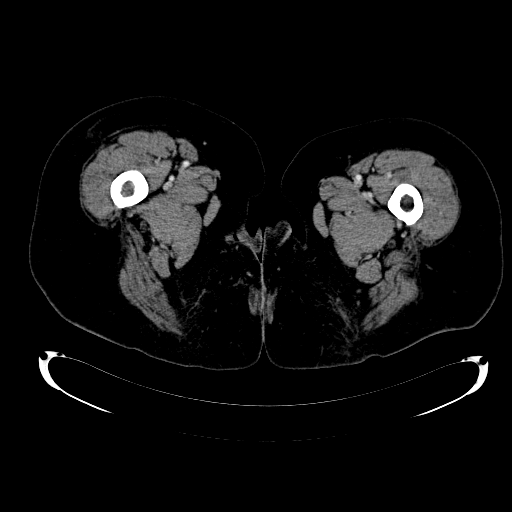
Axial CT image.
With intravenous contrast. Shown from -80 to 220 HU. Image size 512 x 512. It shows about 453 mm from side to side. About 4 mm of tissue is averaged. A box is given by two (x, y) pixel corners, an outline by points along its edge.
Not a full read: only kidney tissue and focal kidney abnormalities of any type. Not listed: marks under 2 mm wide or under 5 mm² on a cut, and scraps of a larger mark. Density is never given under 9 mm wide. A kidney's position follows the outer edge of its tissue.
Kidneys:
This slice is about 25 cm below the level of the kidneys and shows no kidney.